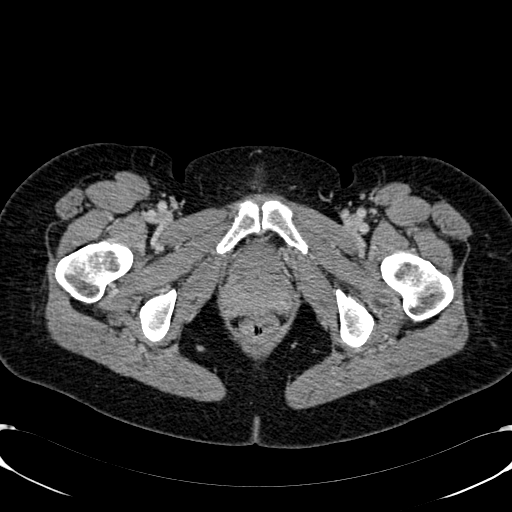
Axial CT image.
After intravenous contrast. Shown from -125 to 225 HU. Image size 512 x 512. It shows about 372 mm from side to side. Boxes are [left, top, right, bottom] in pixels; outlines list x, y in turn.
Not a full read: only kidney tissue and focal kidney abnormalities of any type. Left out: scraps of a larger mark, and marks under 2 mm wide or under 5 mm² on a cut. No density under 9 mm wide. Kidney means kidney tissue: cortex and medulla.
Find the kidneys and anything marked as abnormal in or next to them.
The slice lies below the level of the kidneys, by about 18 cm; no kidney tissue is cut.